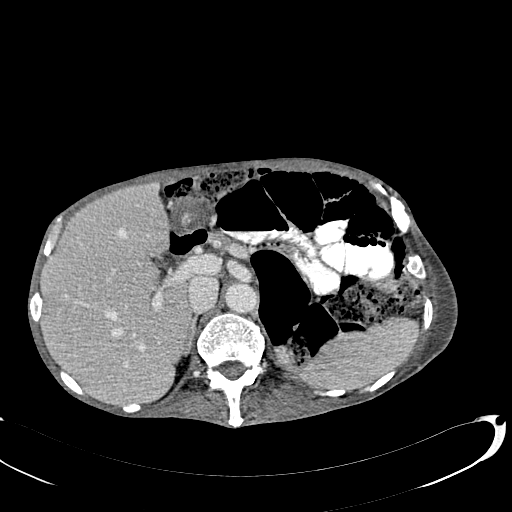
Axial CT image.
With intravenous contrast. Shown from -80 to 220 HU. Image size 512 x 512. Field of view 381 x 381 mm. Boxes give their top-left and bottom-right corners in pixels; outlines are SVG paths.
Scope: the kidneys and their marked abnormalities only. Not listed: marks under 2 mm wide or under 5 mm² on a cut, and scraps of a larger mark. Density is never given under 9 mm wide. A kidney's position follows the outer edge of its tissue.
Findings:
No kidney is on this slice, which lies less than 3 cm above the level of the kidney.